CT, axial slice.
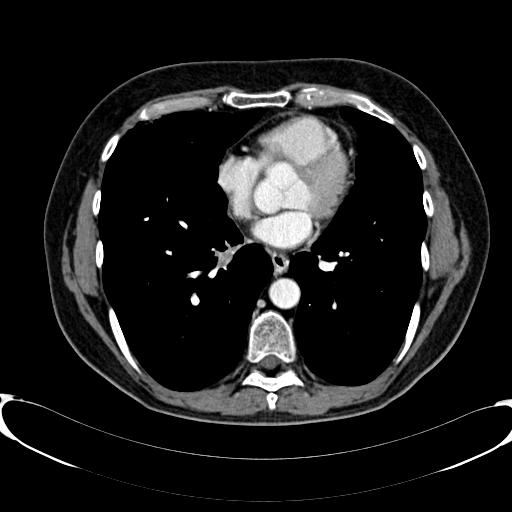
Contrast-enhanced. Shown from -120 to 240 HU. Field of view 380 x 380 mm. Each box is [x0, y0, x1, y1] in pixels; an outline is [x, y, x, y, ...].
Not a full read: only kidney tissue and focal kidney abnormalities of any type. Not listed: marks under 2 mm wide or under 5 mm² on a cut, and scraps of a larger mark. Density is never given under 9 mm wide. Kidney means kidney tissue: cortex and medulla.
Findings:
No kidney is on this slice, which lies about 13 cm above the level of the kidneys.